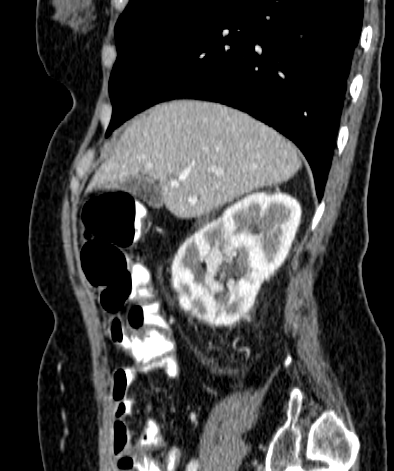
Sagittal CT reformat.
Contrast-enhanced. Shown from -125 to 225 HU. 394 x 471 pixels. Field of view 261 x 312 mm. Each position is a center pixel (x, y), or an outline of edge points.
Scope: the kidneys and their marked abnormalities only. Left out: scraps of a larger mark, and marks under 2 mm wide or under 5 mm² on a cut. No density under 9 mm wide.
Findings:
Right kidney tissue: outline (252, 193) (264, 193) (269, 197) (275, 193) (287, 193) (291, 195) (301, 207) (301, 221) (295, 234) (295, 238) (291, 243) (283, 262) (280, 267) (272, 274) (272, 276) (269, 279) (266, 279) (260, 285) (260, 288) (253, 302) (253, 306) (246, 317) (235, 326) (207, 326) (195, 319) (180, 306) (171, 274) (173, 261) (184, 242) (213, 220) (222, 211) (227, 208) (230, 208) (247, 195) (250, 195).
Focal abnormality of the right kidney, upper pole, 8 x 4 mm, at center (270, 193).